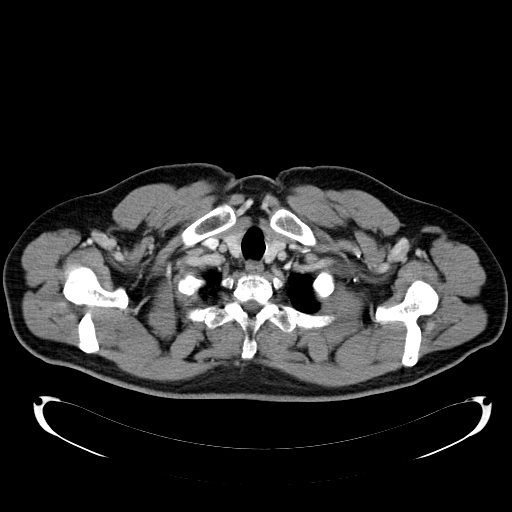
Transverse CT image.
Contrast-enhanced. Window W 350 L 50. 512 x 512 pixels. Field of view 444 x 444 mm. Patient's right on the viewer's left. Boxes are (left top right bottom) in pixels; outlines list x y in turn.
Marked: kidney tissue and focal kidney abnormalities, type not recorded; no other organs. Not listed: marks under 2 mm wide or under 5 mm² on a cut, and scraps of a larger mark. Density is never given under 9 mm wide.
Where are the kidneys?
The slice lies above the level of the kidneys, by roughly 28 cm; no kidney tissue is cut.
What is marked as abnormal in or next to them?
None.